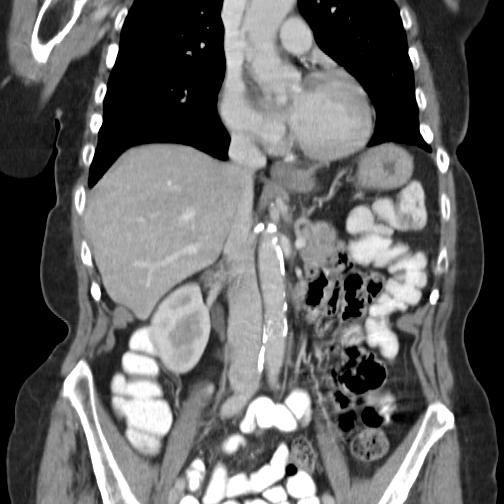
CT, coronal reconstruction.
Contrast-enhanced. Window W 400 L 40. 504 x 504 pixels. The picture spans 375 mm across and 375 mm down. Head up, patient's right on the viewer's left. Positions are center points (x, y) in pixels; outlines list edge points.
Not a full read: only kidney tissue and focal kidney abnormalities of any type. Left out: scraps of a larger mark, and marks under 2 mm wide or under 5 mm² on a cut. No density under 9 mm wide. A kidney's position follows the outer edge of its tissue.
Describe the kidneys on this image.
Right kidney tissue: outline (187, 284) (194, 284) (199, 287) (202, 303) (209, 314) (210, 334) (206, 346) (195, 366) (189, 371) (176, 372) (170, 370) (164, 365) (160, 353) (157, 349) (154, 330) (152, 326) (154, 316) (162, 306) (163, 301) (182, 286). The left kidney is not seen on this cut.
The right kidney shows no marked lesion here.